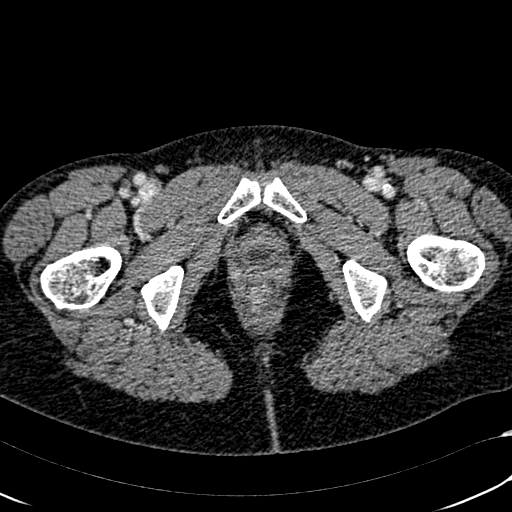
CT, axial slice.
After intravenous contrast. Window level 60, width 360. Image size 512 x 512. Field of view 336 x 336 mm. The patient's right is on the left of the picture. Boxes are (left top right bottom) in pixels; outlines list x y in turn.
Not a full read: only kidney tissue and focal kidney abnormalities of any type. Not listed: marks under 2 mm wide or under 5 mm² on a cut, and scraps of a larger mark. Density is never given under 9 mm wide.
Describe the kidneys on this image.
The slice lies below the level of the kidneys, by about 19 cm; no kidney tissue is cut.